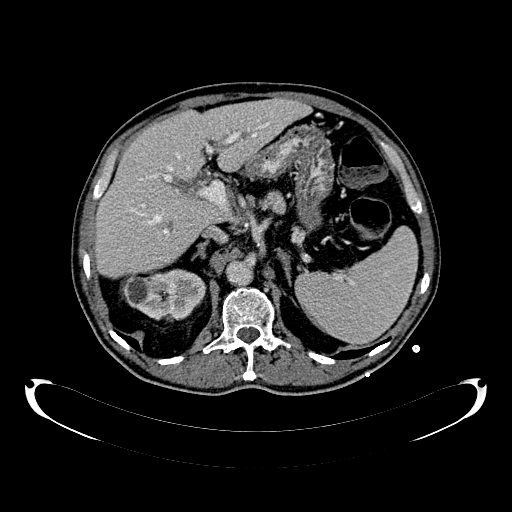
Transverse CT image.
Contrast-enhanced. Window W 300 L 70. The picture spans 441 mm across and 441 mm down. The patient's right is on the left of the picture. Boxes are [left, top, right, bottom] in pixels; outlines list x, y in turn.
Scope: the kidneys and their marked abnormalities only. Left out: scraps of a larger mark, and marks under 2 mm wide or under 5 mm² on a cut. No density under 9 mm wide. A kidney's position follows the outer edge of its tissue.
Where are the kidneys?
Right kidney tissue: outline [170, 270, 187, 270, 193, 274, 198, 275, 205, 283, 206, 295, 197, 310, 193, 311, 189, 316, 181, 320, 174, 320, 166, 315, 161, 318, 153, 319, 143, 313, 136, 311, 121, 298, 120, 285, 122, 280, 137, 276, 127, 286, 127, 290, 130, 300, 133, 303, 139, 304, 146, 299, 149, 292, 144, 276, 156, 275]. No left kidney on this image.
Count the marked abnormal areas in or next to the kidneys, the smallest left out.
Two.
- Abnormality of the right kidney, lateral part, 24 x 20 mm, at [126, 277, 150, 305]; mean about 5 HU, close to water in density, darker than the nearby kidney tissue (about 75 HU).
- Abnormality of the right kidney, at [147, 277, 153, 282]; under 5 mm on this cut.